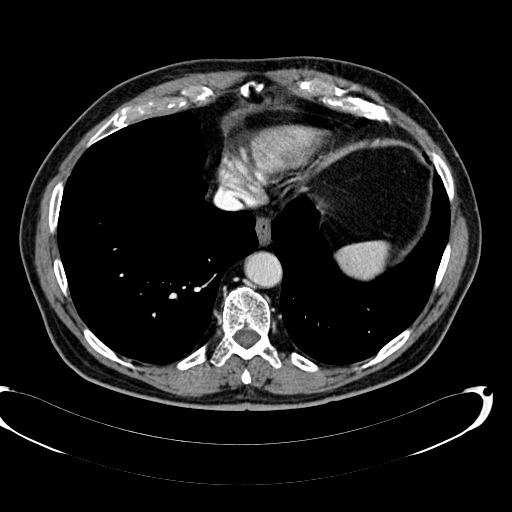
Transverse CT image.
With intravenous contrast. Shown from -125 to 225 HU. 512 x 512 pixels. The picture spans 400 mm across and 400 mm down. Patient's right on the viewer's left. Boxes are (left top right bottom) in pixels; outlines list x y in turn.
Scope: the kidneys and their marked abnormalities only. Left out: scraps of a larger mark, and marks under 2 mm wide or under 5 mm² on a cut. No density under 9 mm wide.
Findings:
The slice lies above the level of the kidney, by about 8 cm; no kidney tissue is cut.